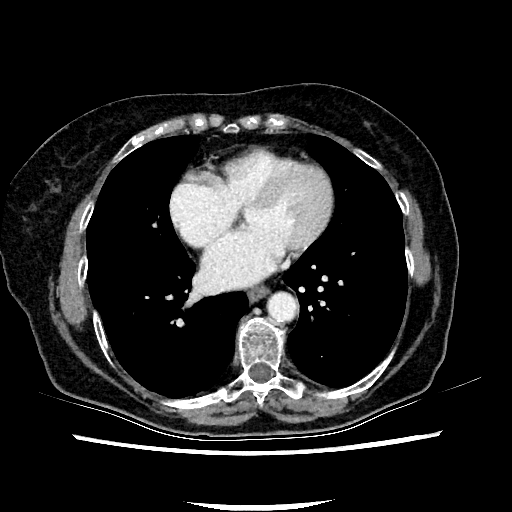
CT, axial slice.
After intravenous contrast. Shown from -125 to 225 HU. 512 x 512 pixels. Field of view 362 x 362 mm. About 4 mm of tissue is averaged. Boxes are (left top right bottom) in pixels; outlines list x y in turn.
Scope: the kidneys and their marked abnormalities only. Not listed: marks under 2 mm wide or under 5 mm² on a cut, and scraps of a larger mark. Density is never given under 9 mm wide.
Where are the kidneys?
No kidney is on this slice, which lies about 10 cm above the level of the kidneys.
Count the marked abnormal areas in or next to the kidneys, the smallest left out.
None.